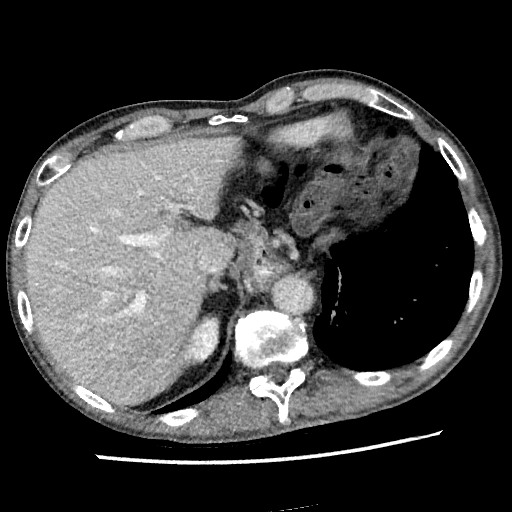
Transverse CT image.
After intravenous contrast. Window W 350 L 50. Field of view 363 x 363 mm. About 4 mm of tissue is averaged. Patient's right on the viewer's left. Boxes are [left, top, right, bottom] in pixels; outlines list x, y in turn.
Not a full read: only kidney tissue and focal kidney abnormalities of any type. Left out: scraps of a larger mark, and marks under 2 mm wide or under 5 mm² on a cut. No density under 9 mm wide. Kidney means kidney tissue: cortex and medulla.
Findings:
Right kidney tissue: outline [205, 317, 216, 317, 217, 322, 219, 323, 219, 329, 217, 329, 219, 330, 219, 334, 217, 335, 217, 346, 214, 348, 213, 353, 206, 360, 194, 362, 193, 364, 186, 364, 185, 358, 183, 355, 185, 354, 186, 347, 188, 346, 190, 337, 192, 336, 193, 330, 196, 328, 197, 324, 201, 322]; the slice crosses its upper pole. No left kidney on this image.
The right kidney shows no marked abnormality here.